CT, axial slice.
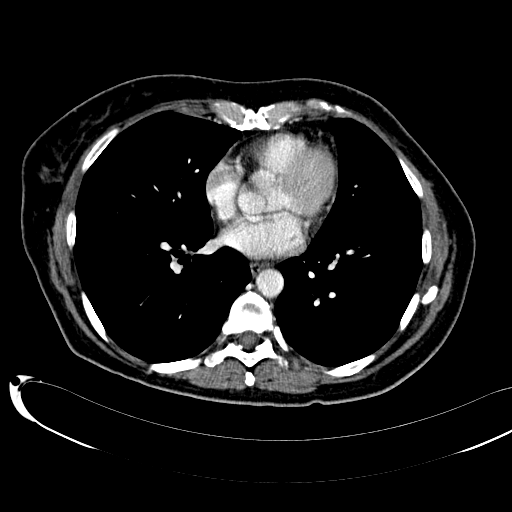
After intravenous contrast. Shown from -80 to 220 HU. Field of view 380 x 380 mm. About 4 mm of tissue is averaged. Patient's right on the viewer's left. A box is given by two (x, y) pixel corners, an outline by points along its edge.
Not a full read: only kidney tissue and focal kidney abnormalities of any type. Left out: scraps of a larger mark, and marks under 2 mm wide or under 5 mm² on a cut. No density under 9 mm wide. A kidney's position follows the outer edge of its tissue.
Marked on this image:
This slice is about 9 cm above the level of the kidneys and shows no kidney.